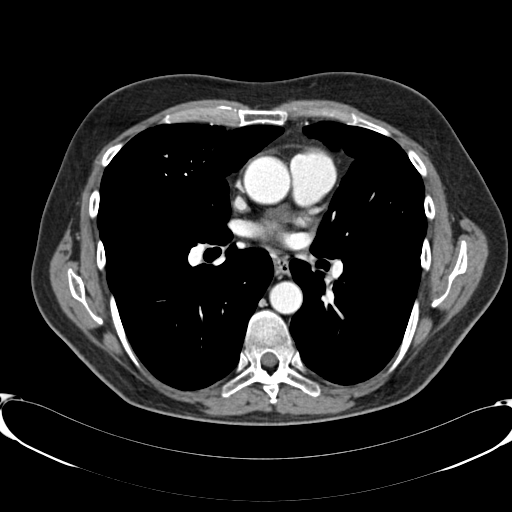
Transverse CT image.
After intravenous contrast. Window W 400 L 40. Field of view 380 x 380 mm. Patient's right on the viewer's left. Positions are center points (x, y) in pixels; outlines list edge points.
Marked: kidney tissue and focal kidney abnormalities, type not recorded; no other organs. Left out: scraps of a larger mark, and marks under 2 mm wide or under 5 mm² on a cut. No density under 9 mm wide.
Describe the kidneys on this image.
This slice is roughly 17 cm above the level of the kidneys and shows no kidney.